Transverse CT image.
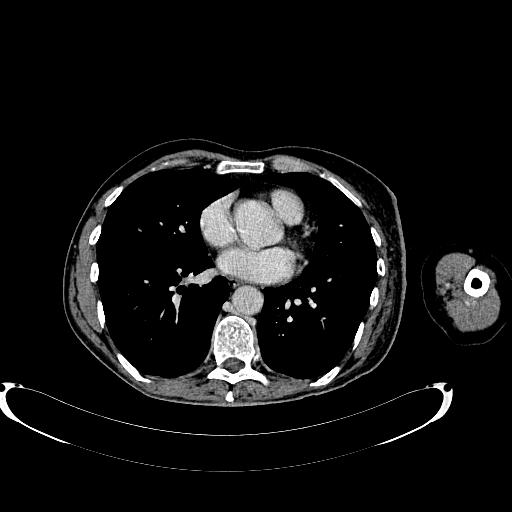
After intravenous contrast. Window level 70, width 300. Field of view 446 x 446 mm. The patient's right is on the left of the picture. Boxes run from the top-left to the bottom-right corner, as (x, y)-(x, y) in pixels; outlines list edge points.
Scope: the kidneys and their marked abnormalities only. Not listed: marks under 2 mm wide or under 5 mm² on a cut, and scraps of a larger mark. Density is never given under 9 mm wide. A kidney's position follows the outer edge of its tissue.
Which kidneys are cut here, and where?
The slice lies above the level of the kidneys, by about 11 cm; no kidney tissue is cut.
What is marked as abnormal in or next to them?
None.